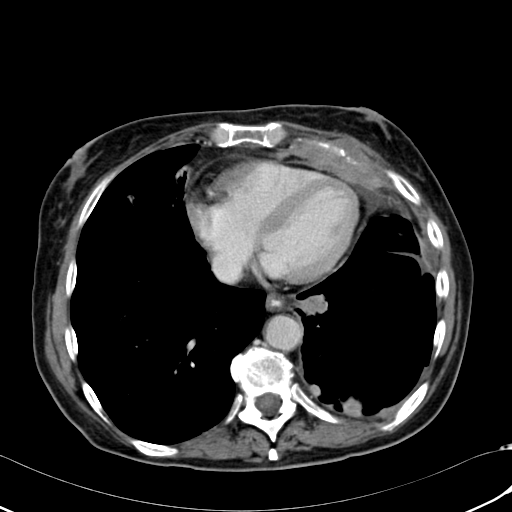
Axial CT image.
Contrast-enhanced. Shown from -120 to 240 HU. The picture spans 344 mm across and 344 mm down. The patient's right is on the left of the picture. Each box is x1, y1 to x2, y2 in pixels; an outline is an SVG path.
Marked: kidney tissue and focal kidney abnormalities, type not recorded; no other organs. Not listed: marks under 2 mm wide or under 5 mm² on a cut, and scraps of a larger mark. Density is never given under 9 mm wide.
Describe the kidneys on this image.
No kidney is on this slice, which lies about 7 cm above the level of the kidneys.